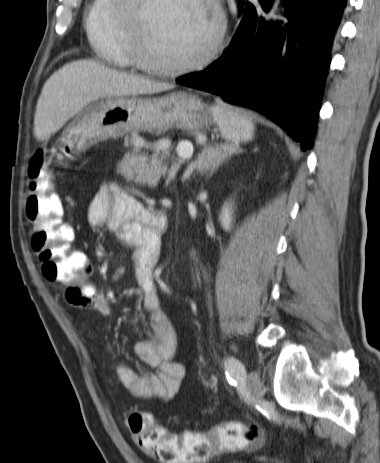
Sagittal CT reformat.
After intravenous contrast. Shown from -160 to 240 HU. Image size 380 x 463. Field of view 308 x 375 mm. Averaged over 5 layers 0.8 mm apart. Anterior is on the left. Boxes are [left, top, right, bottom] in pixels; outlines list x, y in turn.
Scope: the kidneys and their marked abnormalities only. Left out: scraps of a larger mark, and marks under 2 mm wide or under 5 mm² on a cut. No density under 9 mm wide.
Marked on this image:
Left kidney tissue: outline [226, 200, 230, 200, 232, 204, 233, 217, 235, 219, 235, 222, 233, 224, 233, 228, 230, 231, 223, 230, 218, 221, 218, 216, 223, 204].